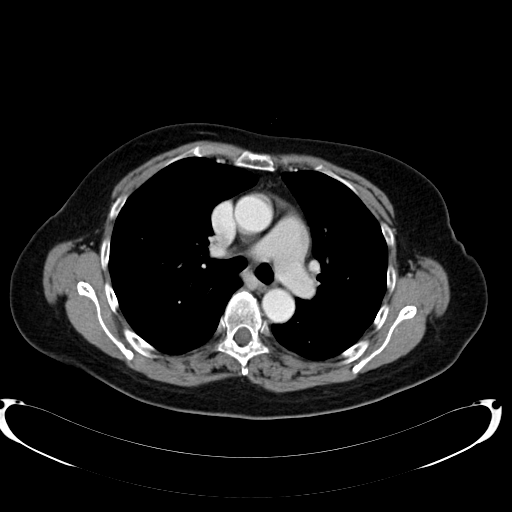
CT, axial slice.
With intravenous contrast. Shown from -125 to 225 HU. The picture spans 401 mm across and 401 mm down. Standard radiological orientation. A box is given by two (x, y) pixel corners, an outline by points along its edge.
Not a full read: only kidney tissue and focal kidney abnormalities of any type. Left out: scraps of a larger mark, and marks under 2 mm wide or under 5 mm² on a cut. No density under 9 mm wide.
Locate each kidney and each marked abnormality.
This slice is about 15 cm above the level of the kidneys and shows no kidney.